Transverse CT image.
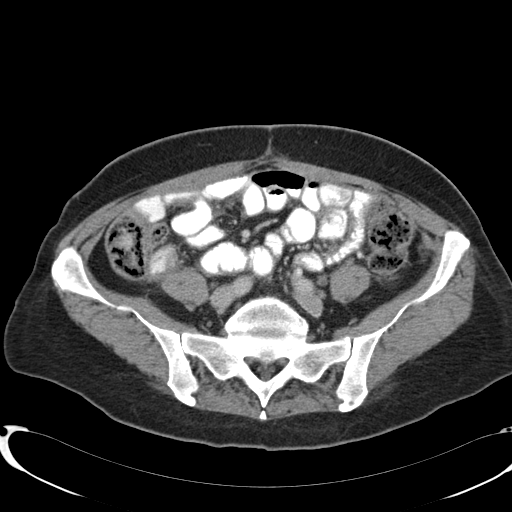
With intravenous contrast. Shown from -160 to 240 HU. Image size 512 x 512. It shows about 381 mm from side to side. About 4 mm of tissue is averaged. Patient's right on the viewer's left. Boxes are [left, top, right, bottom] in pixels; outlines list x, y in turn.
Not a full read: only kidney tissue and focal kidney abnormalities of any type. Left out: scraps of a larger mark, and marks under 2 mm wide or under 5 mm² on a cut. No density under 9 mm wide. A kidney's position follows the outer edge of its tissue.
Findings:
This slice is roughly 5 cm below the level of the kidneys and shows no kidney.